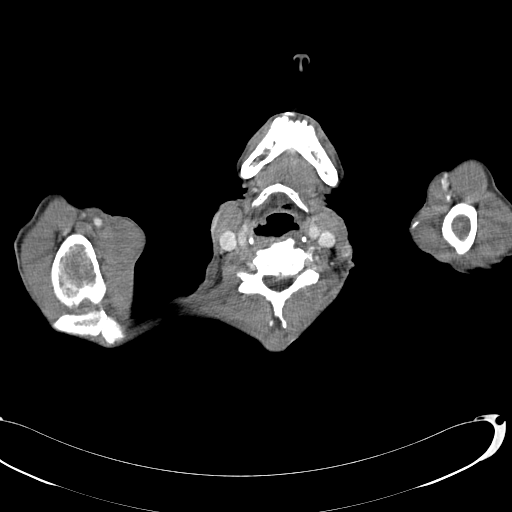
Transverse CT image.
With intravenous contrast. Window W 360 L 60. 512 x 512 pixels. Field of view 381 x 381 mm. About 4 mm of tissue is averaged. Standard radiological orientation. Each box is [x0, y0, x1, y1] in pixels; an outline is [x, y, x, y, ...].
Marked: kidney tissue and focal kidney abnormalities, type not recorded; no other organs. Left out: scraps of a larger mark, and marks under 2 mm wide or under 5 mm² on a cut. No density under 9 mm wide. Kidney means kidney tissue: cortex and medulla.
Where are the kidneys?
No kidney is on this slice, which lies about 37 cm above the level of the kidney.
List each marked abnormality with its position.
None.